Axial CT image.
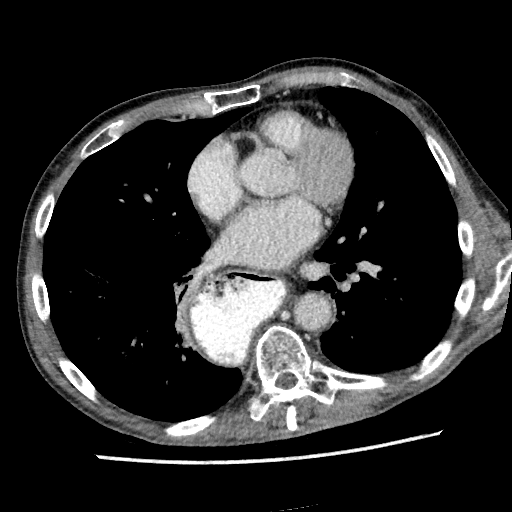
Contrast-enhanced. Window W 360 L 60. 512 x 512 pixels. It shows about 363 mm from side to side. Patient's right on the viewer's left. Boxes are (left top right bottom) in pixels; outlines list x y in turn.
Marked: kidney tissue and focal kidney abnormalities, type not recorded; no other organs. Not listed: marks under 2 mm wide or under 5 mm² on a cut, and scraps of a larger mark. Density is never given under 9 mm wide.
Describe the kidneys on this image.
No kidney is on this slice, which lies about 6 cm above the level of the kidneys.